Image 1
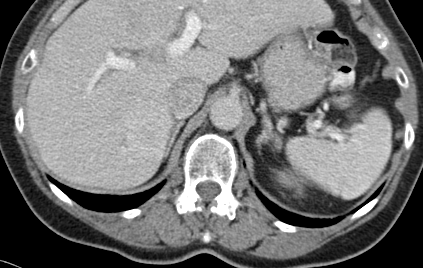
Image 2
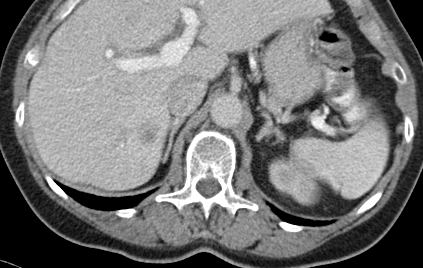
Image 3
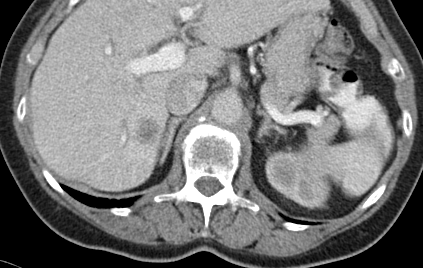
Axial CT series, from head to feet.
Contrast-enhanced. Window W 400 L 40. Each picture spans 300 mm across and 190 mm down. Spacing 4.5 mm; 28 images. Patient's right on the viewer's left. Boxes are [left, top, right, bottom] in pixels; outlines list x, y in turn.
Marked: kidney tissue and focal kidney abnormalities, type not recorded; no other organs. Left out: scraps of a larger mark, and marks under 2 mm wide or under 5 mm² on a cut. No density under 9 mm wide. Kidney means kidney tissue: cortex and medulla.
Left kidney: first seen on image 1. On image 2, left kidney [268, 157, 321, 206]. Images 1 to 3: no abnormality recorded.
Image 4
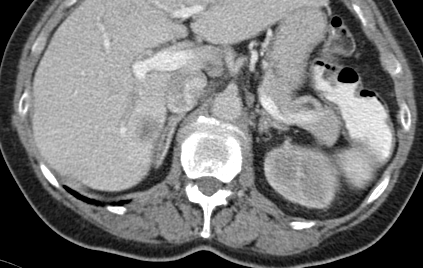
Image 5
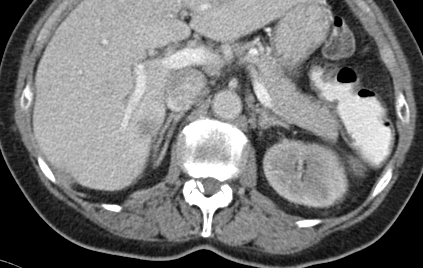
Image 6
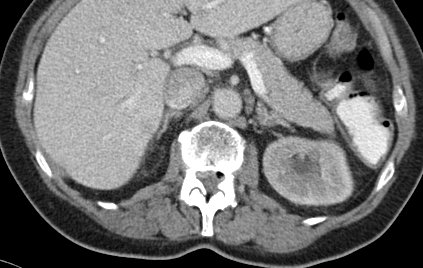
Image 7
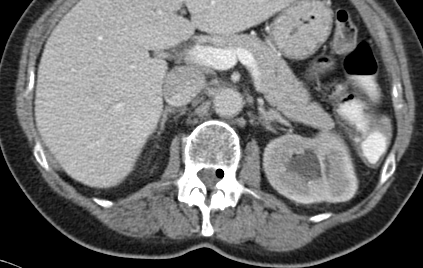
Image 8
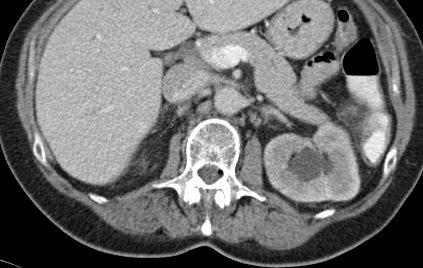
Image 7: left kidney [260, 132, 359, 206]. Images 4 to 8: no abnormality recorded.
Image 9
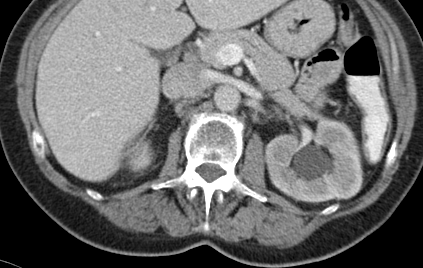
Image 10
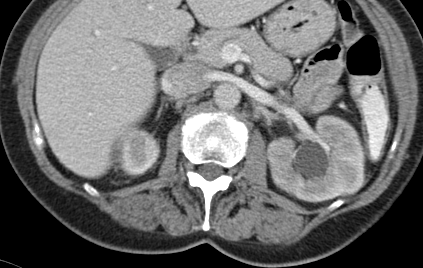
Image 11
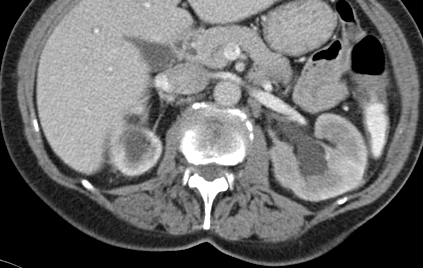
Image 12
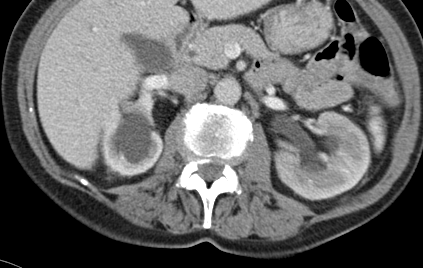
The right kidney comes into view on image 9. On image 12, right kidney [99, 111, 165, 177] and left kidney [272, 109, 372, 202]. Images 9 to 12: no abnormality recorded.
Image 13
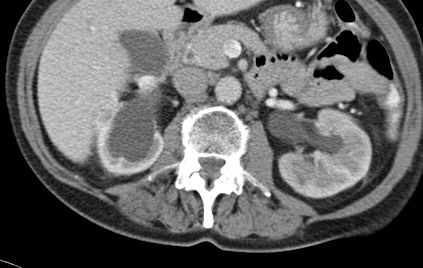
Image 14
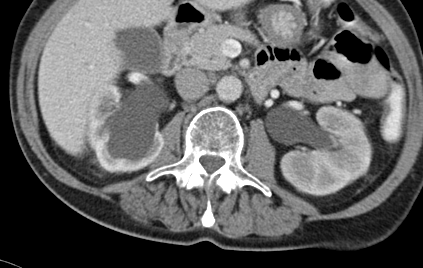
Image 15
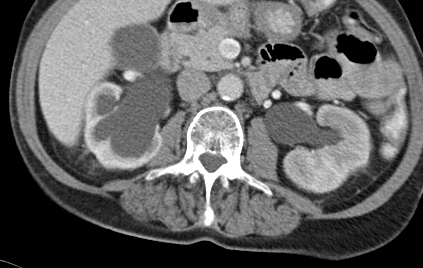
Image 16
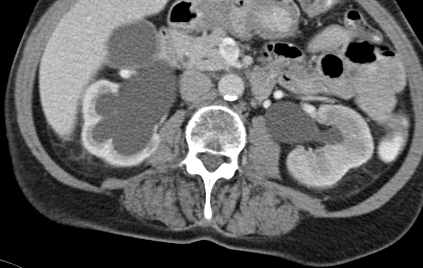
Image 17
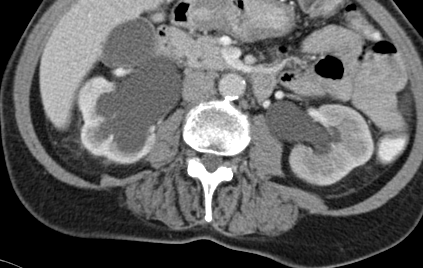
Image 13: right kidney [94, 95, 165, 177] and left kidney [276, 106, 374, 199]. No abnormality is marked on images 13 to 17.
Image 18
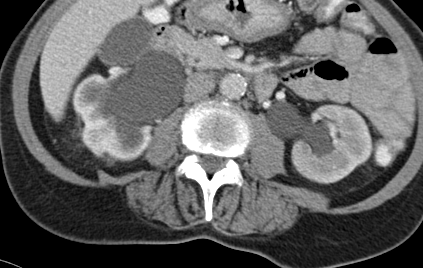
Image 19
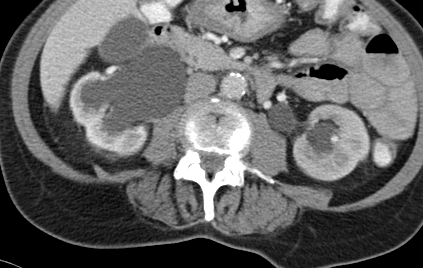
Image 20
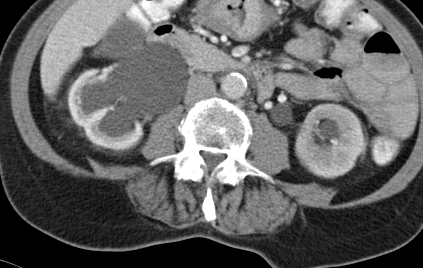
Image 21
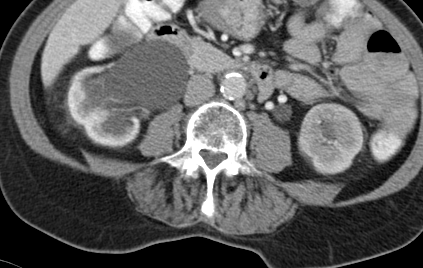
Image 18: right kidney [72, 73, 153, 163] and left kidney [290, 102, 374, 185].
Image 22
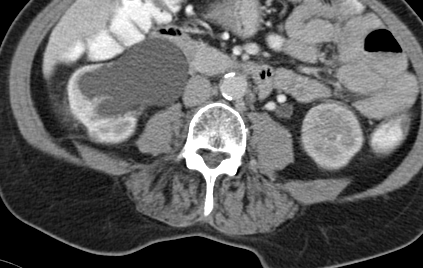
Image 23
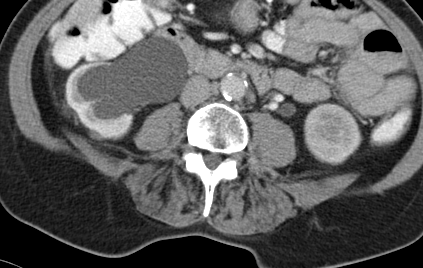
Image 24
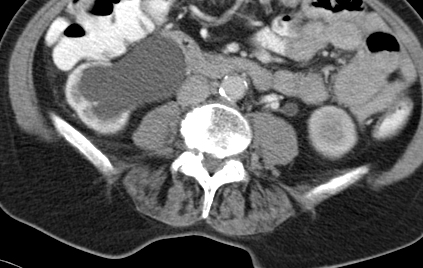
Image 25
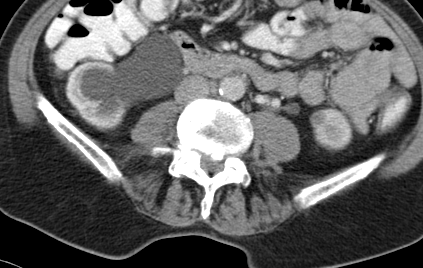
On image 23, right kidney [64, 60, 134, 141] and left kidney [303, 102, 363, 167]. Abnormality of the right kidney, 10 by 5 mm, seen from image 22 to 23; on image 23 it is at [88, 130, 103, 141]. The left kidney shows an abnormality that goes on past image 25.
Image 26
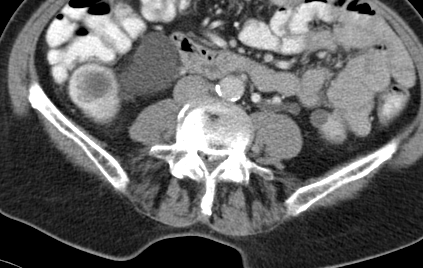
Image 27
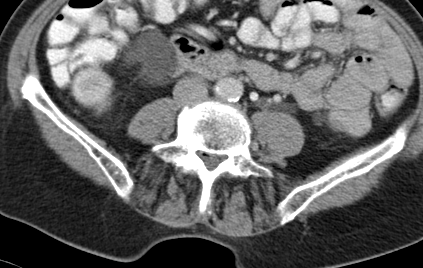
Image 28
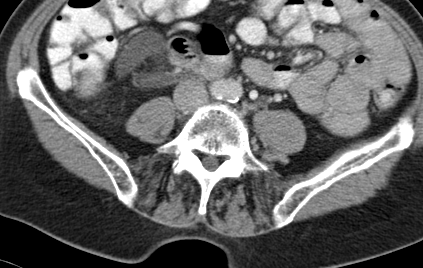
Image 28: right kidney [79, 76, 98, 97]. Abnormality of the left kidney, lower pole, 13 by 12 mm, on images 25 to 27, widest on image 26 at [310, 109, 330, 129]; about 25 HU inside, lower than the kidney tissue beside it (about 100 HU). The left kidney ends on image 26. Right kidney: last seen on image 28.
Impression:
Right kidney: about 80 mL of kidney tissue, one marked abnormality.
The left kidney measures about 13 cm from pole to pole (tissue volume about 200 mL), with one marked abnormality seen on these images.